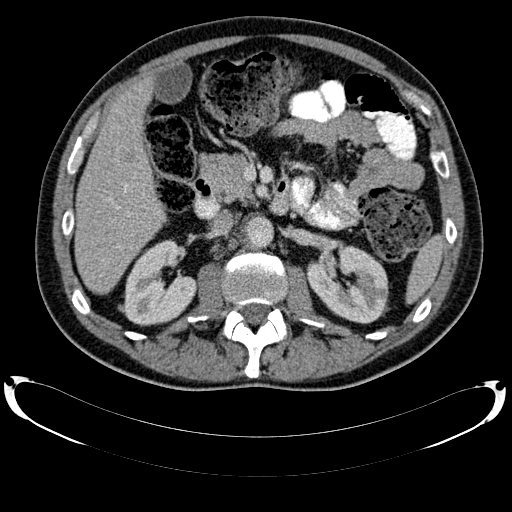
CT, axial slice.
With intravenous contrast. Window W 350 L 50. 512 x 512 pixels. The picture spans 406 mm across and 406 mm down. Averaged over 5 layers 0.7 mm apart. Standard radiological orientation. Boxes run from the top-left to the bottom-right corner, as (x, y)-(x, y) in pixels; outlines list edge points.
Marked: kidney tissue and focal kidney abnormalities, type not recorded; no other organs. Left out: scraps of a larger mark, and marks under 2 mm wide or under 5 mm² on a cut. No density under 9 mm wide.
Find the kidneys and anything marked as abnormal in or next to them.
Right kidney tissue: outline (165, 242) (176, 243) (178, 247) (178, 261) (176, 266) (164, 268) (162, 270) (160, 274) (164, 281) (163, 288) (165, 290) (168, 290) (176, 277) (181, 275) (183, 277) (193, 277) (196, 279) (197, 285) (195, 294) (184, 311) (179, 316) (160, 324) (141, 326) (129, 321) (126, 317) (127, 309) (124, 305) (127, 279) (135, 263) (147, 250), cut through its mid portion. Left kidney tissue: outline (345, 247) (357, 248) (372, 256) (382, 266) (388, 277) (388, 297) (386, 302) (386, 308) (384, 312) (375, 321) (369, 323) (357, 323) (342, 318) (343, 316) (331, 309) (314, 291) (309, 283) (310, 266) (314, 263) (319, 263) (325, 268) (334, 283) (344, 292) (347, 292) (352, 287) (359, 285) (359, 277) (354, 274) (346, 273) (340, 265) (339, 251); the slice crosses its mid portion.
The right kidney has a focal abnormality of 8 by 6 mm, posterolateral part, at (117, 303)-(128, 314).
No focal abnormality is recorded in the left kidney on this cut.